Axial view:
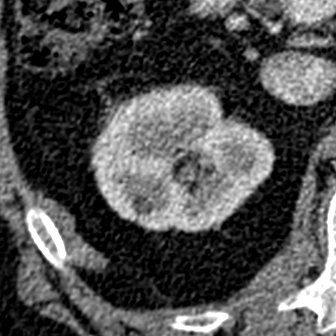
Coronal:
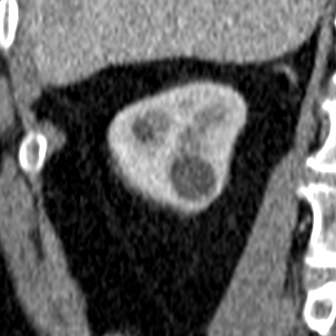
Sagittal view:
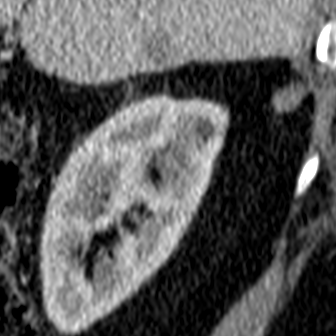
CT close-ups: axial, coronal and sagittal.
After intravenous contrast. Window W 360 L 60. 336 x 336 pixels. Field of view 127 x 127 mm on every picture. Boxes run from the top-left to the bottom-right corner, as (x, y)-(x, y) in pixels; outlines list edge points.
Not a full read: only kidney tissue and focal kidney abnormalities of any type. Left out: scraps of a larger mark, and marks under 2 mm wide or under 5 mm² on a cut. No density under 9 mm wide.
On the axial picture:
Right kidney tissue: outline (181, 83) (200, 83) (205, 86) (213, 86) (218, 91) (220, 96) (220, 106) (223, 111) (223, 119) (230, 123) (245, 123) (248, 126) (265, 133) (273, 146) (273, 168) (271, 172) (253, 188) (253, 190) (241, 202) (240, 206) (225, 221) (222, 221) (217, 226) (210, 226) (197, 231) (184, 231) (176, 226) (172, 226) (170, 228) (148, 228) (138, 221) (126, 218) (110, 205) (110, 200) (103, 193) (93, 168) (93, 146) (95, 144) (95, 139) (102, 130) (105, 124) (105, 119) (110, 114) (113, 106) (119, 105) (154, 88) (169, 88); the slice crosses its upper pole.
- 9 x 8 mm focal abnormality of the right kidney, posterolateral part, at (128, 191)-(155, 217).
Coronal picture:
Right kidney tissue: outline (198, 77) (211, 77) (216, 80) (227, 81) (243, 99) (245, 105) (245, 122) (240, 130) (238, 138) (233, 145) (230, 158) (228, 182) (222, 193) (217, 198) (214, 198) (212, 195) (217, 182) (217, 177) (214, 169) (194, 152) (182, 150) (170, 154) (167, 179) (177, 197) (186, 202) (208, 202) (208, 205) (202, 211) (191, 214) (178, 214) (170, 208) (162, 206) (151, 197) (139, 194) (126, 181) (111, 148) (111, 128) (120, 113) (130, 104) (136, 103) (141, 97) (149, 96) (164, 88) (175, 87) (182, 81) (193, 80).
Focal abnormality of the right kidney, lateral part, 10 x 8 mm, at (129, 118)-(156, 145).
The right kidney has a focal abnormality of 23 x 18 mm, at (165, 147)-(220, 206).
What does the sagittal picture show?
Right kidney tissue: outline (160, 93) (166, 93) (176, 98) (184, 96) (204, 97) (213, 103) (220, 105) (226, 112) (227, 122) (223, 131) (222, 142) (206, 194) (191, 217) (190, 222) (173, 254) (169, 257) (168, 261) (161, 269) (156, 271) (136, 291) (135, 294) (131, 295) (116, 310) (102, 318) (97, 319) (91, 326) (82, 332) (78, 334) (59, 333) (51, 325) (46, 314) (43, 300) (43, 283) (40, 265) (41, 240) (45, 225) (48, 202) (53, 186) (68, 163) (75, 148) (94, 129) (104, 121) (110, 119) (125, 105) (132, 104) (145, 96).
The right kidney has a focal abnormality of 10 x 8 mm, posterior upper pole, at (191, 116)-(217, 145).
The focal abnormality at (128, 191)-(155, 217) (axial), (129, 118)-(156, 145) (coronal) and (191, 116)-(217, 145) (sagittal) is one and the same: right kidney, posterolateral upper pole, 9 mm wide, 8 mm deep and 9 mm tall on these cuts.